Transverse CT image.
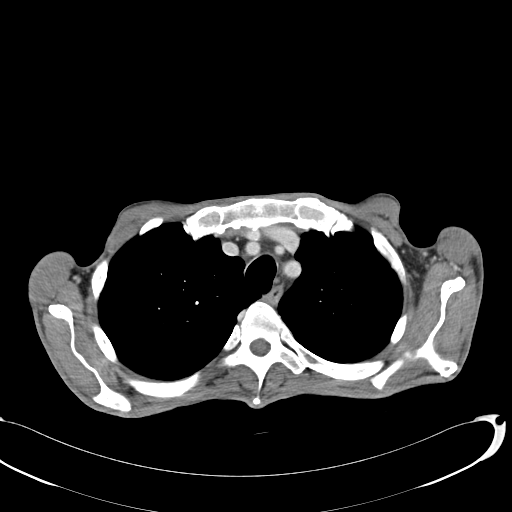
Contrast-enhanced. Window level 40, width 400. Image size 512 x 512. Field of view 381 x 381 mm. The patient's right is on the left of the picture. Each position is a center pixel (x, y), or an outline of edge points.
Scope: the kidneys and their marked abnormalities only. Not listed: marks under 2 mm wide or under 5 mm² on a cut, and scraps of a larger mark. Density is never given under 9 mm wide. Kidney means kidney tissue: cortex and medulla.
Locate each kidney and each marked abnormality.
The slice lies above the level of the kidney, by roughly 27 cm; no kidney tissue is cut.